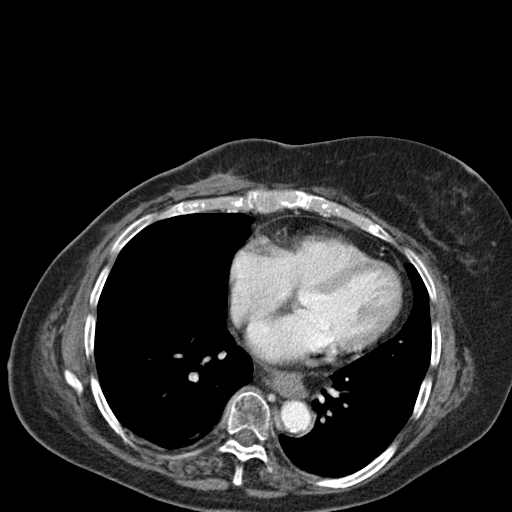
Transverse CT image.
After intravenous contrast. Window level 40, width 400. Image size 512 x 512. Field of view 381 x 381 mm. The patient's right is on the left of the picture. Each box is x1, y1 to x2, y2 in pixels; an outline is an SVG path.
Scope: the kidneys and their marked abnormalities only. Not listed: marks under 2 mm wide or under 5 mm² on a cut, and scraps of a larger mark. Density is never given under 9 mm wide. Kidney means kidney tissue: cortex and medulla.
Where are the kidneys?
No kidney is on this slice, which lies roughly 7 cm above the level of the kidneys.
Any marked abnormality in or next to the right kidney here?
No.
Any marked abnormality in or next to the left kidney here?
No.